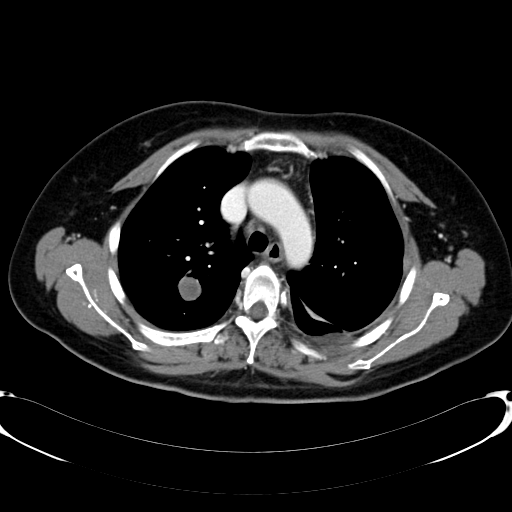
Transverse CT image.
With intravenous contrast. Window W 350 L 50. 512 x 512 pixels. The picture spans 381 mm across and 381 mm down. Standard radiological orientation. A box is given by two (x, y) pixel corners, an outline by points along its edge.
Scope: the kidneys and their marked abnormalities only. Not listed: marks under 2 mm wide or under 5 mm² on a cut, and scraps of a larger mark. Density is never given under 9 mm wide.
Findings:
The slice lies above the level of the kidneys, by about 15 cm; no kidney tissue is cut.